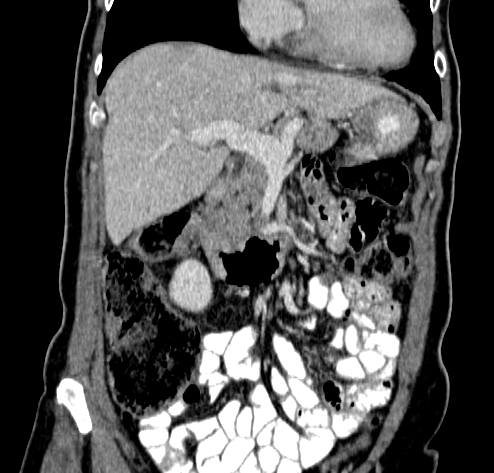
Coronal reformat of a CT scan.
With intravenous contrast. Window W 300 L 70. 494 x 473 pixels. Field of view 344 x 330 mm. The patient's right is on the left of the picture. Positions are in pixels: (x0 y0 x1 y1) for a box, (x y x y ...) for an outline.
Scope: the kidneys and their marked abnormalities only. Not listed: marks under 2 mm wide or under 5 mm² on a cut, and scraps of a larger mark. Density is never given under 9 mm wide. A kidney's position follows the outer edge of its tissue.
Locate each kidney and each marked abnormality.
Right kidney (167 258 214 314). No left kidney on this image.
The right kidney shows no marked focal abnormality here.